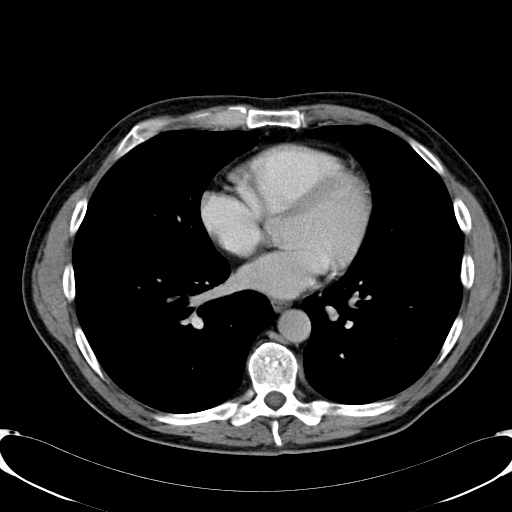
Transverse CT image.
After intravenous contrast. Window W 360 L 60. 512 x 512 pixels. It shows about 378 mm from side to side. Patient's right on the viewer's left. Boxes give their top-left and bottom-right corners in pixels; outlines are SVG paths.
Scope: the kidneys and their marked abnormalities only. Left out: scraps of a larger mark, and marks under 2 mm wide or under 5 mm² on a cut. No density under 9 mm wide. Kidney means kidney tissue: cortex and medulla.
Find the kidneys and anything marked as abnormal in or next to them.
The slice lies above the level of the kidney, by about 11 cm; no kidney tissue is cut.